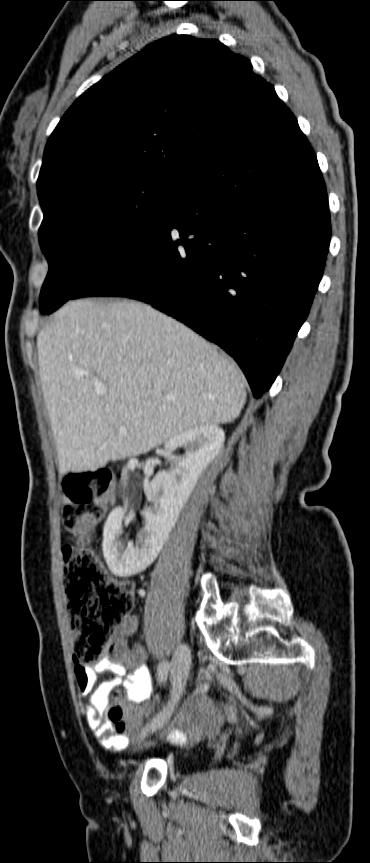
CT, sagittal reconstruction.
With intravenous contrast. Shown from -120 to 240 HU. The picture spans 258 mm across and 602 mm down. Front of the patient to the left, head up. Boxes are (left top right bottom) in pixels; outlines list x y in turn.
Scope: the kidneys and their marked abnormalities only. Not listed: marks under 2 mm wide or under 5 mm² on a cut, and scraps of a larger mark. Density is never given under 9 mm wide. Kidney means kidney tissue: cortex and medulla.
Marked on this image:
The right renal parenchyma is at (100 422 226 579).
No abnormality is recorded in the right kidney on this cut.